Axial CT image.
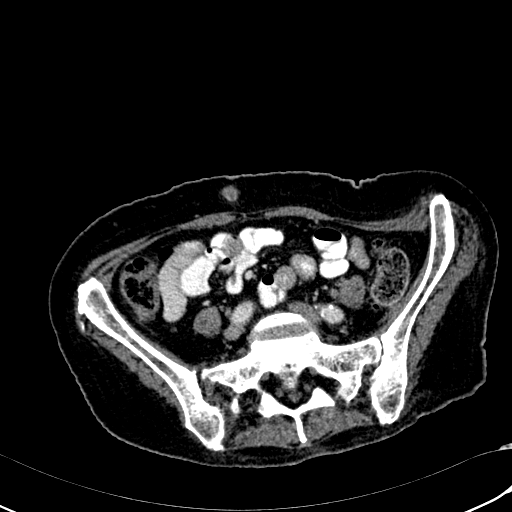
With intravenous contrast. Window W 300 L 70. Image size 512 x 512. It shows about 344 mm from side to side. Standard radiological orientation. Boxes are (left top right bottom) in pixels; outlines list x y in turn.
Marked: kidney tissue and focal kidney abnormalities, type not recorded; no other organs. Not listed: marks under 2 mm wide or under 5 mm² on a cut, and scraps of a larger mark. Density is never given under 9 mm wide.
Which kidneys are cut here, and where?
The slice lies below the level of the kidneys, by roughly 5 cm; no kidney tissue is cut.
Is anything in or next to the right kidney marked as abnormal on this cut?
No.
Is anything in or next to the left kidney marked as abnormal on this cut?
No.